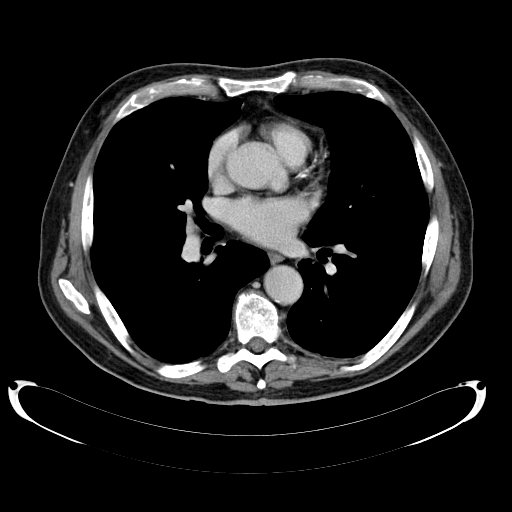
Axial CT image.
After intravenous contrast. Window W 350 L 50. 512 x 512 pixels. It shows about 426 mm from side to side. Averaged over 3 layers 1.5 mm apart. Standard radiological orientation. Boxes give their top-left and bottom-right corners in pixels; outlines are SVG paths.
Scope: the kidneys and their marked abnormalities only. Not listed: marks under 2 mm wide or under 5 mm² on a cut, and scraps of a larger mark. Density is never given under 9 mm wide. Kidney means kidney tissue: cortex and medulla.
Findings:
No kidney is on this slice, which lies about 11 cm above the level of the kidneys.